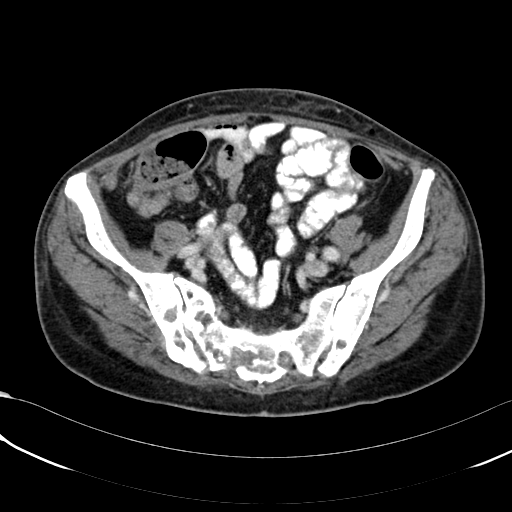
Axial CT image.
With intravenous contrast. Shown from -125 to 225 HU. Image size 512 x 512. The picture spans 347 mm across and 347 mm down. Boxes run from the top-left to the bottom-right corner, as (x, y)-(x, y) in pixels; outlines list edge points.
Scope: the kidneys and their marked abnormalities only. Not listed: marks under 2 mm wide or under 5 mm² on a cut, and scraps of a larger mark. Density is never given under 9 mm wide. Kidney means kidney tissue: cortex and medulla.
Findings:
The slice lies below the level of the kidneys, by about 7 cm; no kidney tissue is cut.